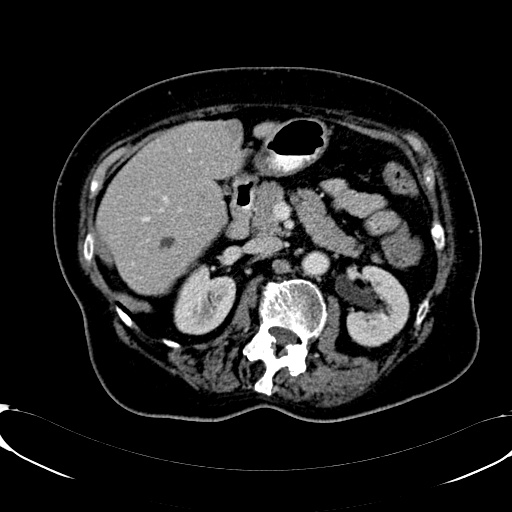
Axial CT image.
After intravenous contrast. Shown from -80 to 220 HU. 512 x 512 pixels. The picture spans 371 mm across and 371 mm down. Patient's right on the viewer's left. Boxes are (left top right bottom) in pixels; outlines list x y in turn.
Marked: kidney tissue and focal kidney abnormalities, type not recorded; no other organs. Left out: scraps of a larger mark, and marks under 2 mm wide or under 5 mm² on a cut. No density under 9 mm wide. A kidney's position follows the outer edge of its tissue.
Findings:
Right kidney tissue: outline (203 265 208 266 211 279 226 276 234 280 236 285 235 302 225 319 216 329 202 335 189 335 181 332 176 327 174 322 174 307 178 294 187 277 193 271), cut through its upper pole. Left kidney tissue: outline (364 266 375 266 392 273 406 289 410 301 408 318 401 331 393 339 384 345 375 347 363 346 356 343 350 337 346 327 347 316 352 310 357 313 362 312 366 314 371 314 386 310 386 304 375 295 370 283 364 282 362 280 360 274 362 274 362 267); the slice crosses its mid portion.
No focal abnormality is marked in the left kidney on this image.